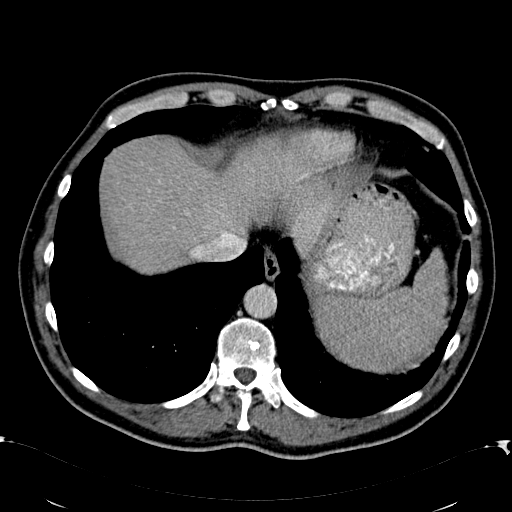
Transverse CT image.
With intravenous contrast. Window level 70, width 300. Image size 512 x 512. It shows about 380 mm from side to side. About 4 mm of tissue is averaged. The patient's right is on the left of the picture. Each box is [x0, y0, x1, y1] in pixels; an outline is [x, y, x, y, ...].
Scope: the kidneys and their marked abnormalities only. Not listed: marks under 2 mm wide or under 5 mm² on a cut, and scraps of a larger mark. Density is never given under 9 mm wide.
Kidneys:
This slice is less than 3 cm above the level of the kidneys and shows no kidney.